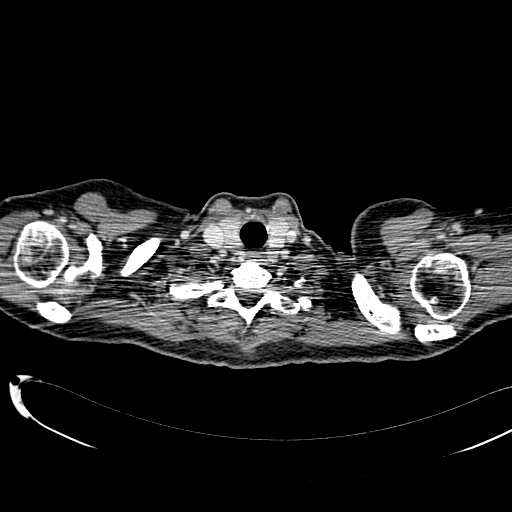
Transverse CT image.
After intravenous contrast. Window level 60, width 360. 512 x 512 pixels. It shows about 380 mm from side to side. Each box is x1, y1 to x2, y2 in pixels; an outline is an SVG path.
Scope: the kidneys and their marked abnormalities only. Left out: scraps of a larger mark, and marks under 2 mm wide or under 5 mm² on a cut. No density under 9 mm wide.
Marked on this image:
This slice is roughly 26 cm above the level of the kidneys and shows no kidney.